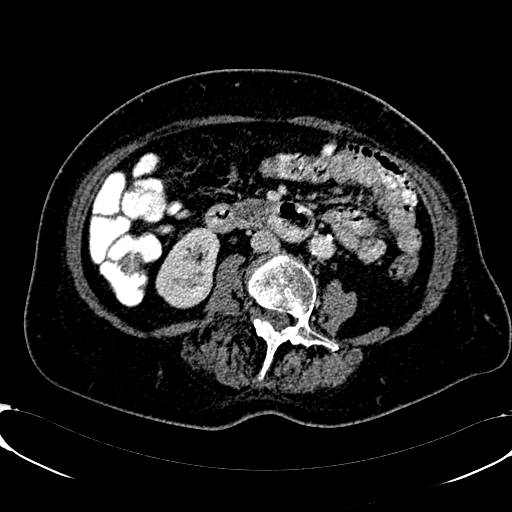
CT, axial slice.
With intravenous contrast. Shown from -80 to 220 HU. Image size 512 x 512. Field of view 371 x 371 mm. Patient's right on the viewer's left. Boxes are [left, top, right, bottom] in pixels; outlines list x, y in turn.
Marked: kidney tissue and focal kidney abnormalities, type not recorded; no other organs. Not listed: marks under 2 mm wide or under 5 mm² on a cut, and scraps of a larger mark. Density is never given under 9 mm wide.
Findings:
Right kidney [153, 226, 222, 311]. This cut lies at the very end of the left kidney.
The right kidney shows no marked focal lesion here.